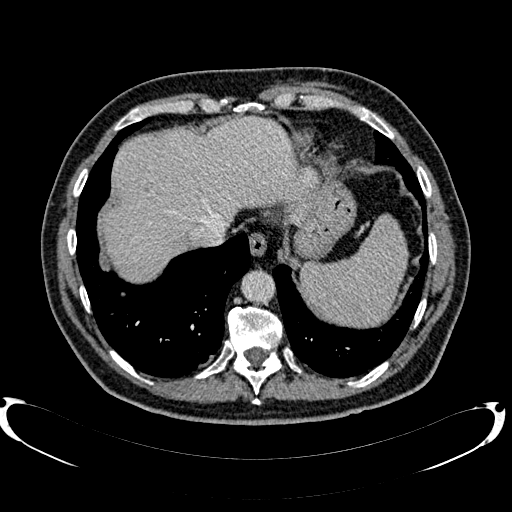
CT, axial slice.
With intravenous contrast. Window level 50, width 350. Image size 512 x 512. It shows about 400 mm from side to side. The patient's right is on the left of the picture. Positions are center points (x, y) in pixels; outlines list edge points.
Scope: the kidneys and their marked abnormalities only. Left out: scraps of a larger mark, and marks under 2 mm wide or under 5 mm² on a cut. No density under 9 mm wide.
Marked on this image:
This slice is about 3 cm above the level of the kidneys and shows no kidney.